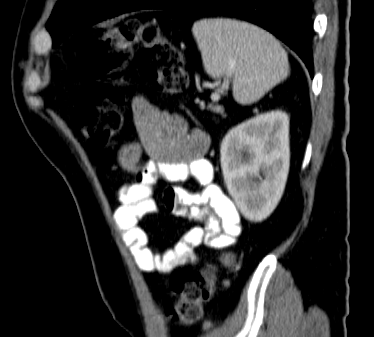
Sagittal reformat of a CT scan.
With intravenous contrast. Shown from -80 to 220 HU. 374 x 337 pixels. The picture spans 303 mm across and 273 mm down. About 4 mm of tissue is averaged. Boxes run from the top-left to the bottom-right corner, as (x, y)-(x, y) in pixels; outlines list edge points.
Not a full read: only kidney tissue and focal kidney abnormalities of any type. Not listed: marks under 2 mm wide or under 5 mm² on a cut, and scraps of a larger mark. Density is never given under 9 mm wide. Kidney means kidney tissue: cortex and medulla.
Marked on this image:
The left renal parenchyma is at (218, 108)-(292, 225).
No focal abnormality is marked in the left kidney on this image.